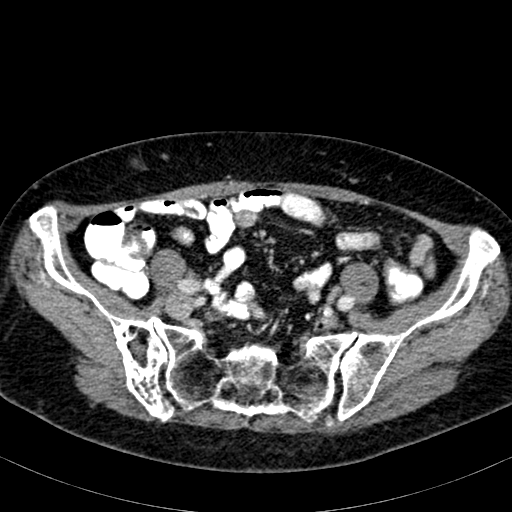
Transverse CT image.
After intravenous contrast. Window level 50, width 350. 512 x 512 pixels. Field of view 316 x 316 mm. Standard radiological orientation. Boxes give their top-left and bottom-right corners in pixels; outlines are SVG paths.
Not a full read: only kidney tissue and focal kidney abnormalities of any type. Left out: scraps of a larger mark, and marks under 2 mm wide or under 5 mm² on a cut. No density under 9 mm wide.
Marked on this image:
This slice is roughly 9 cm below the level of the kidneys and shows no kidney.